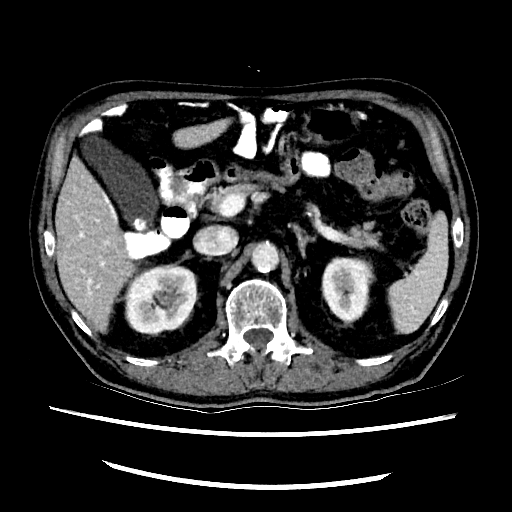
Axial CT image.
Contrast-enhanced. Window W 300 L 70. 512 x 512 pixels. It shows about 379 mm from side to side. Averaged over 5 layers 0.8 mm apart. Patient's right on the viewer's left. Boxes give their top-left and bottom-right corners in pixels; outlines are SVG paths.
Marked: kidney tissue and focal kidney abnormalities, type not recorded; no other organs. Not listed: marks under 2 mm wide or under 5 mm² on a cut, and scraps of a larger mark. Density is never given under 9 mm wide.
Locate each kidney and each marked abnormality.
Right kidney x1=124 y1=264 x2=199 y2=336, at the level of its upper third. Left kidney x1=321 y1=256 x2=375 y2=324, cut through its upper third.
No focal abnormality is marked in either kidney on this image.